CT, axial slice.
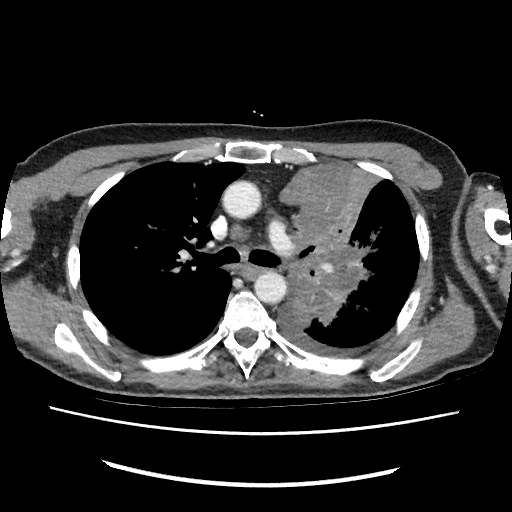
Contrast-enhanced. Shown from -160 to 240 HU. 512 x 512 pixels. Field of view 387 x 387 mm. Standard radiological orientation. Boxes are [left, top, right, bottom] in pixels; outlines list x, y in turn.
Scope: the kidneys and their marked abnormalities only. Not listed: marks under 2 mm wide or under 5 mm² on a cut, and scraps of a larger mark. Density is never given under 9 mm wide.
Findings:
The slice lies above the level of the kidney, by about 18 cm; no kidney tissue is cut.